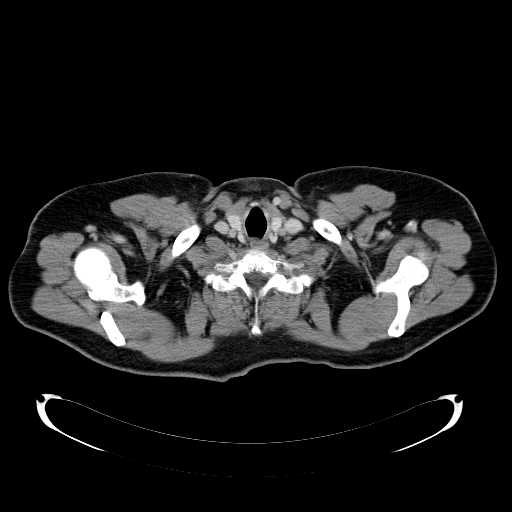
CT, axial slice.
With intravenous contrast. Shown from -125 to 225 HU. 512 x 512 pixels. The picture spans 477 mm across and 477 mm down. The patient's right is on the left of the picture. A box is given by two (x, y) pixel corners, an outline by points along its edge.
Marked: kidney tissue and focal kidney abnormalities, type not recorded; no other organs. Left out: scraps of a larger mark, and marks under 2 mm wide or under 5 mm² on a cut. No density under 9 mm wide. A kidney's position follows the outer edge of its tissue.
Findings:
This slice is roughly 26 cm above the level of the kidneys and shows no kidney.